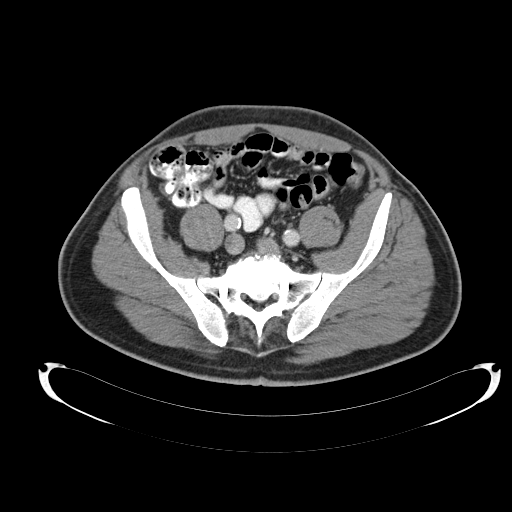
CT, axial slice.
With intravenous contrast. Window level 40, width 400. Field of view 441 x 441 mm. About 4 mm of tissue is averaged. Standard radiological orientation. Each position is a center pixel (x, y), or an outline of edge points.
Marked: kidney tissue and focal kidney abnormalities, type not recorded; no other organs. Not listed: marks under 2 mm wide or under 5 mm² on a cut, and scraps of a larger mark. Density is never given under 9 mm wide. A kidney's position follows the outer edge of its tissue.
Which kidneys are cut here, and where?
No kidney is on this slice, which lies roughly 8 cm below the level of the kidneys.
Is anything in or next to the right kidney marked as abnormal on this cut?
No.
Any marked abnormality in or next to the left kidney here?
No.